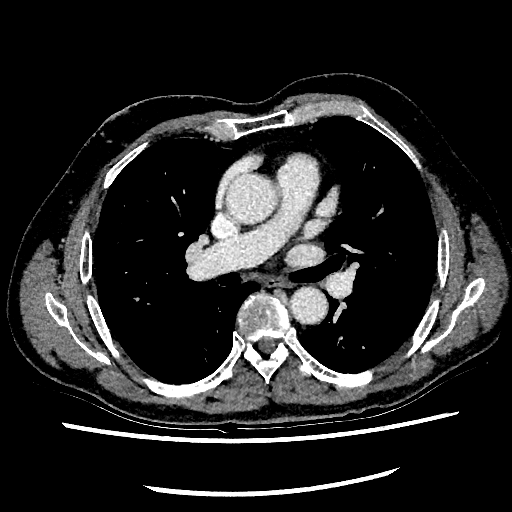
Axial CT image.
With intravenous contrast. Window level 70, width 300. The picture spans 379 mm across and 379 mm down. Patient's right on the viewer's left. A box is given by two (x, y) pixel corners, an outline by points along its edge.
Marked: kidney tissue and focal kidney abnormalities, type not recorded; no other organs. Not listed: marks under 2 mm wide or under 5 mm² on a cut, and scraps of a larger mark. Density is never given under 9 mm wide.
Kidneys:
The slice lies above the level of the kidneys, by about 16 cm; no kidney tissue is cut.